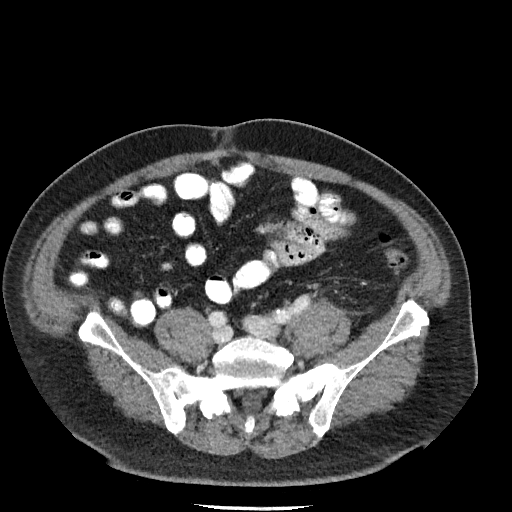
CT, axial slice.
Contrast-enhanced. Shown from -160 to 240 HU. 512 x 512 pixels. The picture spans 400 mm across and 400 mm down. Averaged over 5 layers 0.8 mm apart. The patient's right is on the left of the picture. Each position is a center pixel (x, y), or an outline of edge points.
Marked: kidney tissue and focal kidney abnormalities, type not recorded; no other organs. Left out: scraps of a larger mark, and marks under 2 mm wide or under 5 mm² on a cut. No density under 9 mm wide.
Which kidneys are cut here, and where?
This slice is about 5 cm below the level of the kidney and shows no kidney.
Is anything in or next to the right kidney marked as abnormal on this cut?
No.
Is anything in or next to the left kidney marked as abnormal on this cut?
No.